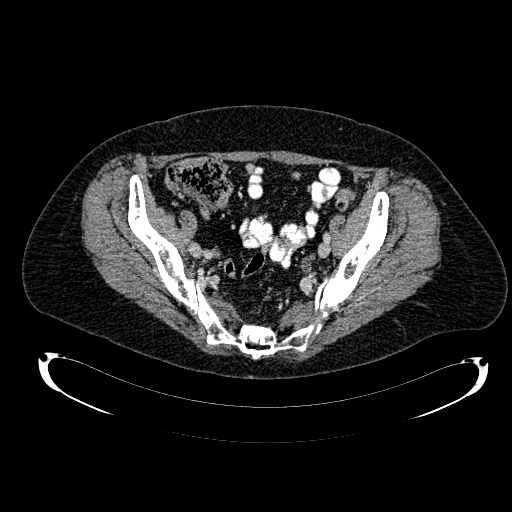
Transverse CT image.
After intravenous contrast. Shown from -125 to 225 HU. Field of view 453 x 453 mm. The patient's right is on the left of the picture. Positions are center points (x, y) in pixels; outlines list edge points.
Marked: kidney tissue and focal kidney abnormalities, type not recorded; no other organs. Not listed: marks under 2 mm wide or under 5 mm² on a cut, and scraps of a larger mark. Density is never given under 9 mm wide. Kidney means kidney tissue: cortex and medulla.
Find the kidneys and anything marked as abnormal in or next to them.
This slice is about 9 cm below the level of the kidneys and shows no kidney.